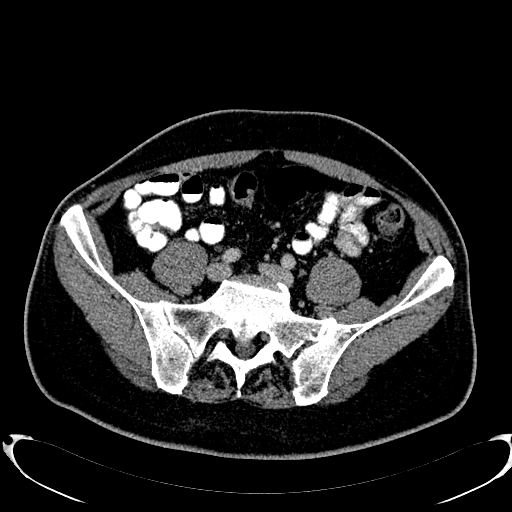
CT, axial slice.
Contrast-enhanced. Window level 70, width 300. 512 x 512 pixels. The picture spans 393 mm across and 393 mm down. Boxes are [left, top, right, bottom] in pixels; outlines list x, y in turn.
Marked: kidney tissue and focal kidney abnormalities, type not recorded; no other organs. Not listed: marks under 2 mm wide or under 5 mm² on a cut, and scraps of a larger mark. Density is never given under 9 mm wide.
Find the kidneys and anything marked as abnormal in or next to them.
This slice is about 6 cm below the level of the kidneys and shows no kidney.